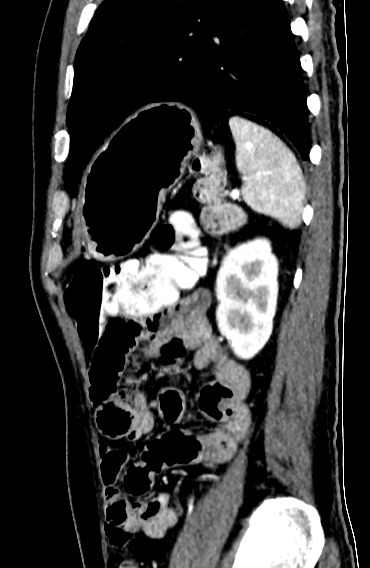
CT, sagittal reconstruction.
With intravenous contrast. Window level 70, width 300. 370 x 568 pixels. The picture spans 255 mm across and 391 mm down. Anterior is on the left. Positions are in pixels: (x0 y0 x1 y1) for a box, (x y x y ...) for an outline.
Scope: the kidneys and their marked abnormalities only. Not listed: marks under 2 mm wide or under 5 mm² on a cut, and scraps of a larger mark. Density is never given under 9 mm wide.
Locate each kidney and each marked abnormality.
The left renal parenchyma is at (214 237 280 361).
No focal abnormality is marked in the left kidney on this image.